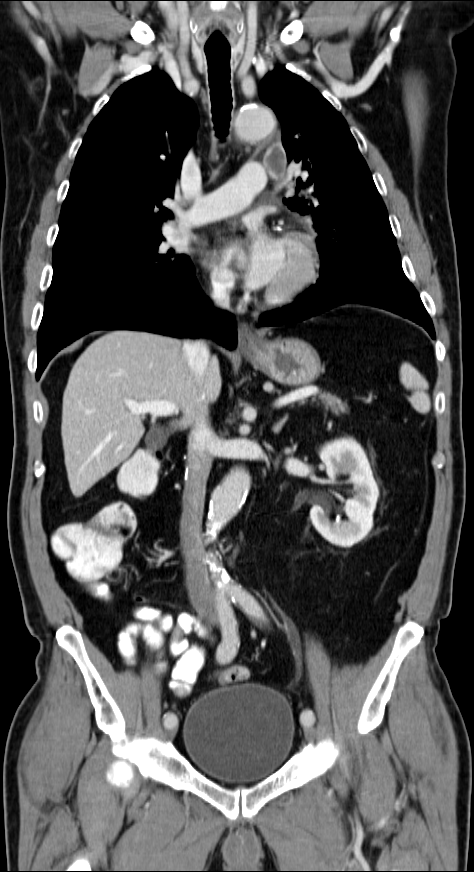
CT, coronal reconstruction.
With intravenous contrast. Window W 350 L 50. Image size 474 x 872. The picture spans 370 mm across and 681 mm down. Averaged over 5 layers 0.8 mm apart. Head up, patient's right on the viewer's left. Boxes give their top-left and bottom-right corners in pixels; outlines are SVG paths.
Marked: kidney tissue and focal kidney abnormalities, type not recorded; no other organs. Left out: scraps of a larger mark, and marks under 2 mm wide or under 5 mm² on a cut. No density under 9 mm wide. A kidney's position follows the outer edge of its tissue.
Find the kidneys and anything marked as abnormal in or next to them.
The right renal fossa holds no kidney. Left kidney x1=308 y1=436 x2=381 y2=549.
The left kidney shows no marked abnormality here.